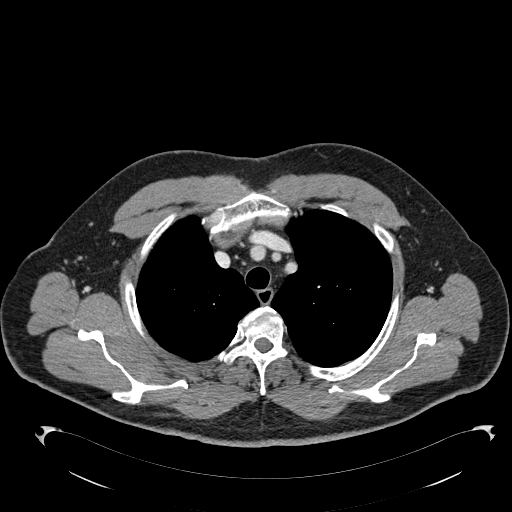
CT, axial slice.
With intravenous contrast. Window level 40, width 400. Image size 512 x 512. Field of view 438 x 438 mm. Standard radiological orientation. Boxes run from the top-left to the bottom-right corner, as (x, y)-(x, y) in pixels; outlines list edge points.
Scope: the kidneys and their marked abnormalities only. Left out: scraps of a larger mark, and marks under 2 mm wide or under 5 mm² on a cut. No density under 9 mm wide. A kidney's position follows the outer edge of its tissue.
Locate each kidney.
The slice lies above the level of the kidneys, by about 23 cm; no kidney tissue is cut.
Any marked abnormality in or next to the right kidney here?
No.
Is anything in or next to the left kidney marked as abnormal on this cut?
No.